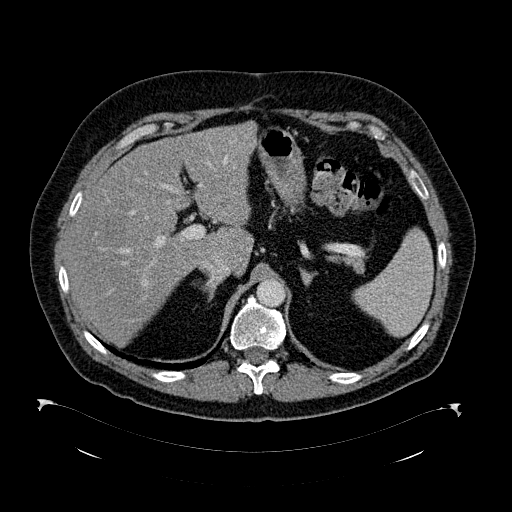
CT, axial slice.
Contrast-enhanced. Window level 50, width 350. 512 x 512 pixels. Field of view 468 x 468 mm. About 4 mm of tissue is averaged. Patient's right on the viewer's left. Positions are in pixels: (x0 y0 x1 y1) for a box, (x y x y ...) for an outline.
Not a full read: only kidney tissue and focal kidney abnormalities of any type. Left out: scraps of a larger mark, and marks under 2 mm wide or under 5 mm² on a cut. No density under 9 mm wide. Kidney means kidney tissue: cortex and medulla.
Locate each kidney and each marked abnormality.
No kidney is on this slice, which lies less than 3 cm above the level of the kidneys.